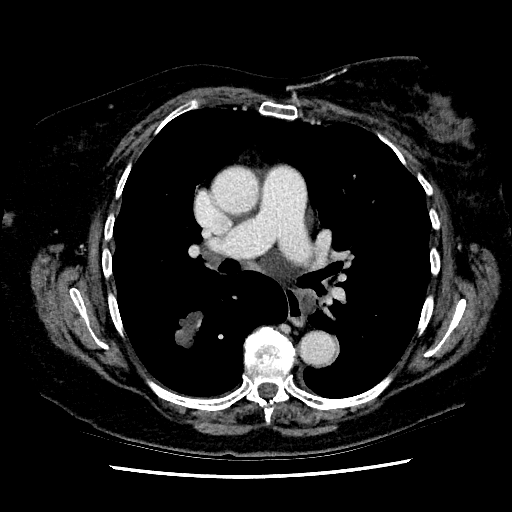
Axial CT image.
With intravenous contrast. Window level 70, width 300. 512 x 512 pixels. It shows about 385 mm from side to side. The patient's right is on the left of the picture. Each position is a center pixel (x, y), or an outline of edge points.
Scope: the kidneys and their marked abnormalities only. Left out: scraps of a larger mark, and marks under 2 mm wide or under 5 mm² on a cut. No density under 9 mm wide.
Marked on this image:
The slice lies above the level of the kidneys, by roughly 9 cm; no kidney tissue is cut.